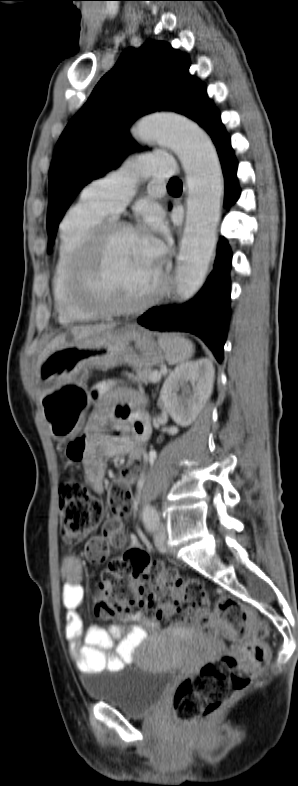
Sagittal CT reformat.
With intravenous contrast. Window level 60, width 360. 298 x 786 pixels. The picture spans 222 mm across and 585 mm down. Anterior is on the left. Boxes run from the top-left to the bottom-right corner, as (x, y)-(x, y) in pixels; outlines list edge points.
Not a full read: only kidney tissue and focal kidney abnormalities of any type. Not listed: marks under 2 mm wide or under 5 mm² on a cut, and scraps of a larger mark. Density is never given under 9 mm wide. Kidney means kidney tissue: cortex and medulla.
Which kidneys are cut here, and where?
Left kidney tissue: (158, 355)-(217, 429).
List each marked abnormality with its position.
The left kidney shows no marked abnormality here.